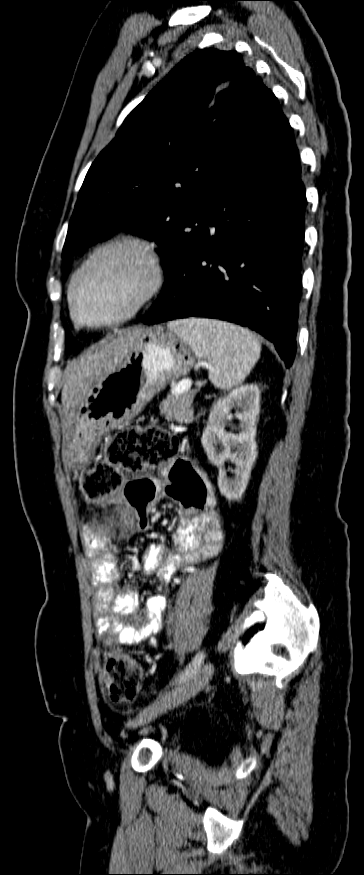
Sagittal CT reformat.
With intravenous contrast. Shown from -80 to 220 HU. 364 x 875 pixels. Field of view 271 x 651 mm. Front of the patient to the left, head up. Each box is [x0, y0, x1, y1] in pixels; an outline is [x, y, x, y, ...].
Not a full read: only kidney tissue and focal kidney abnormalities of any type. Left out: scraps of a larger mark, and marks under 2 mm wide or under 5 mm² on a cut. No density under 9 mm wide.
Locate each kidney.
Left kidney [199, 383, 263, 504].
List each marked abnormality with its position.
No focal abnormality is marked in the left kidney on this image.